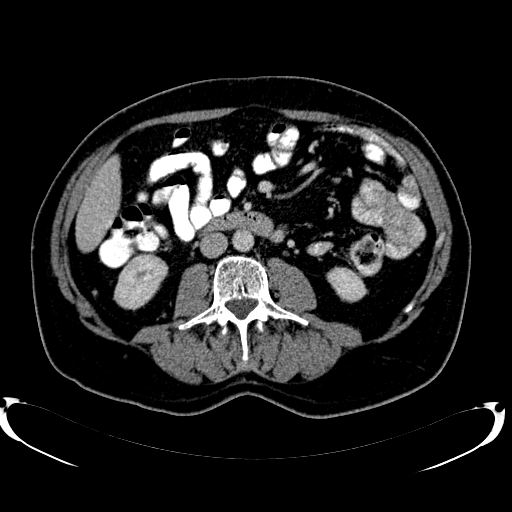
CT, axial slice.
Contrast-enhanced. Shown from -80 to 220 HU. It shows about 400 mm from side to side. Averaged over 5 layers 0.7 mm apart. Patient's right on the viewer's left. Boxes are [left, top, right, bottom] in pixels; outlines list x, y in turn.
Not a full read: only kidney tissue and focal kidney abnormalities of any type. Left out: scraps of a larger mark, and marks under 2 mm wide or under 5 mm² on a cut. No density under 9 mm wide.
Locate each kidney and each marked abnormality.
Right kidney [113, 253, 170, 312], at the level of its lower pole. The left renal parenchyma is at [324, 266, 369, 304]; the slice crosses its lower pole.
No focal lesion is recorded in either kidney on this cut.